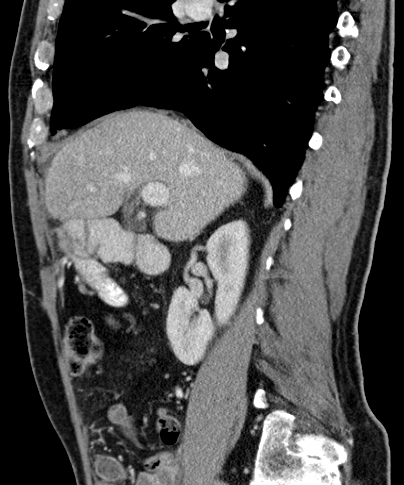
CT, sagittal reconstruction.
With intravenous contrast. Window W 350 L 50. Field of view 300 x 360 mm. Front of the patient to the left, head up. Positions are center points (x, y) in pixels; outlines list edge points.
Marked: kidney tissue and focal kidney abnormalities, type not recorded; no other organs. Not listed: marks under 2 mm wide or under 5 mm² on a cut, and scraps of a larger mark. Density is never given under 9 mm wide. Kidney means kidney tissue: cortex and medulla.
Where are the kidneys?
Right kidney tissue: in two parts, outline (179, 286) (186, 287) (196, 297) (198, 300) (199, 314) (201, 310) (204, 310) (211, 315) (211, 324) (214, 335) (204, 351) (199, 363) (194, 365) (184, 364) (176, 357) (171, 349) (170, 341) (166, 335) (166, 318) (169, 311) (169, 306) (171, 303) (172, 295) (176, 288) and outline (237, 220) (243, 220) (248, 224) (248, 232) (250, 236) (248, 265) (246, 269) (246, 278) (241, 293) (241, 302) (229, 323) (222, 326) (217, 321) (214, 306) (214, 299) (218, 286) (207, 263) (206, 245) (208, 239) (219, 227).
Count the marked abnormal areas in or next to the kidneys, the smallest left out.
None to list on this cut.